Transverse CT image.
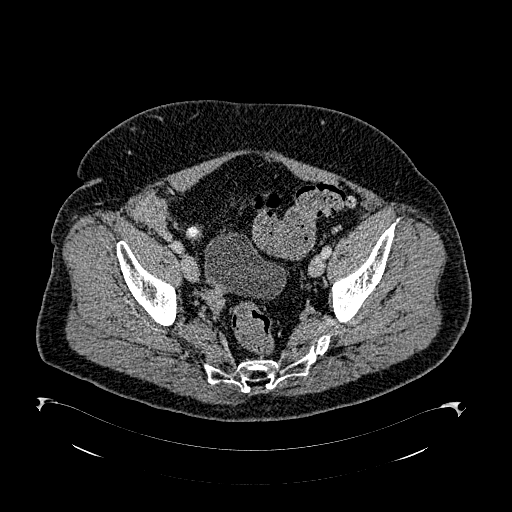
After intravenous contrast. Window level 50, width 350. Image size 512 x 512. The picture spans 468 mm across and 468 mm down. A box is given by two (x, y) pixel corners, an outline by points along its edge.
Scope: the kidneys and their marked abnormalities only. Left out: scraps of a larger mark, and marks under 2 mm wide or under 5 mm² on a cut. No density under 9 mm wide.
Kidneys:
This slice is about 16 cm below the level of the kidneys and shows no kidney.